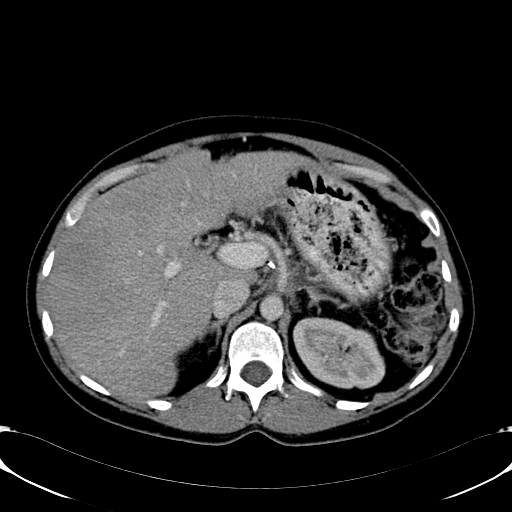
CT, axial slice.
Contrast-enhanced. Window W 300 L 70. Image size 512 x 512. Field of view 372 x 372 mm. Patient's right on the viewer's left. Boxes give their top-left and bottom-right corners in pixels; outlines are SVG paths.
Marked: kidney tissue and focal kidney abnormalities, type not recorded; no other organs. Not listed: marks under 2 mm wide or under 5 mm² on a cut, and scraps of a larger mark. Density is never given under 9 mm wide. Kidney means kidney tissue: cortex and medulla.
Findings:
The right kidney ends at about this level. The left renal parenchyma is at x1=290 y1=316 x2=388 y2=391.
No focal lesion is recorded in the left kidney on this cut.